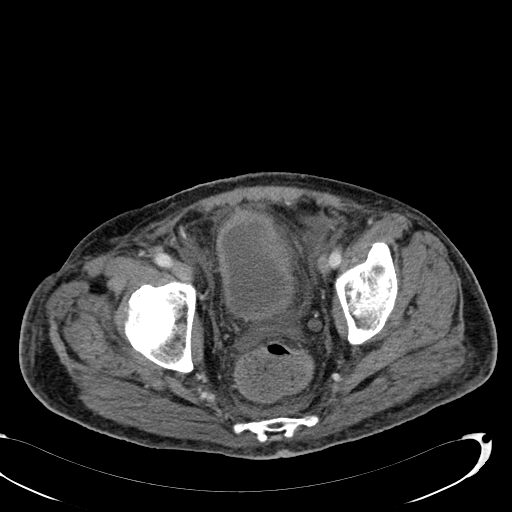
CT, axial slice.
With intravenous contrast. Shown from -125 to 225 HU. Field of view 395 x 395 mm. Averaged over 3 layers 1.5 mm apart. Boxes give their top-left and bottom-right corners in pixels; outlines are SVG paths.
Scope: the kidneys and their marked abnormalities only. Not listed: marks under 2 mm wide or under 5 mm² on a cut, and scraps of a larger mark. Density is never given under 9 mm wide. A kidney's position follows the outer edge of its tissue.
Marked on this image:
No kidney is on this slice, which lies about 10 cm below the level of the kidneys.